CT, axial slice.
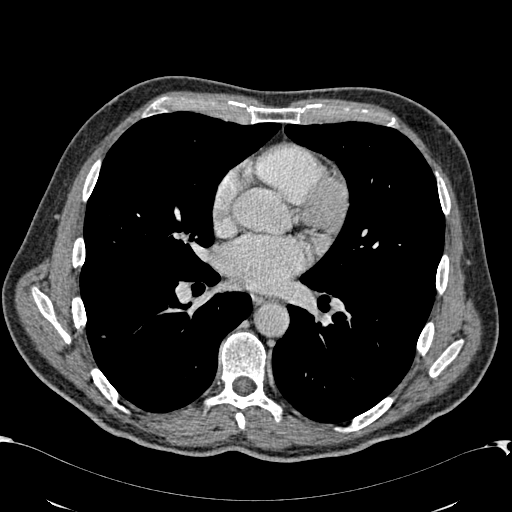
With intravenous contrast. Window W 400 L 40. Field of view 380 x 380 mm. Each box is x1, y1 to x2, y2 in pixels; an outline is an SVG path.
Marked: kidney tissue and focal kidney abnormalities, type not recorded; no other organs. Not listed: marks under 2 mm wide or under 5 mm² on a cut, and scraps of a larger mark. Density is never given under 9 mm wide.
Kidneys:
The slice lies above the level of the kidneys, by roughly 10 cm; no kidney tissue is cut.